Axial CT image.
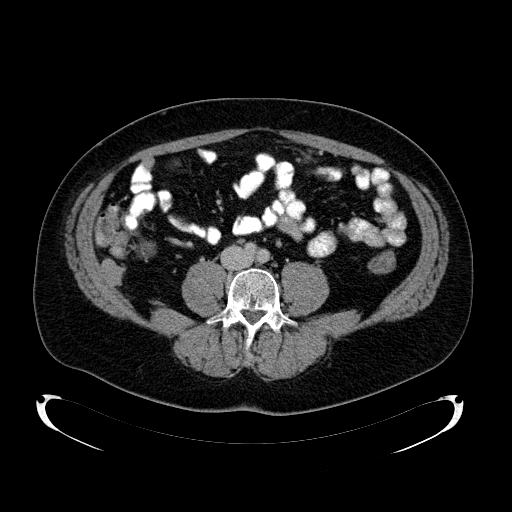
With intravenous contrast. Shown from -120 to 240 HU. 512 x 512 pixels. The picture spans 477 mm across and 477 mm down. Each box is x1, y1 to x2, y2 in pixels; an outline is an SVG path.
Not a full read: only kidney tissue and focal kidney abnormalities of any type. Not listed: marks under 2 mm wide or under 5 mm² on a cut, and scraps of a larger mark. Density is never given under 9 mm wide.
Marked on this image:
No kidney is on this slice, which lies about 3 cm below the level of the kidneys.